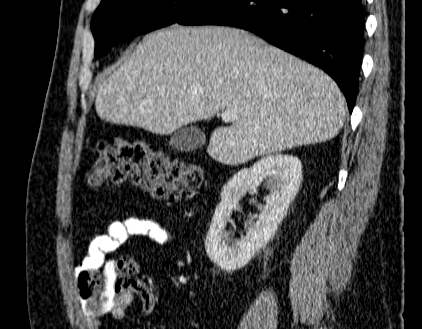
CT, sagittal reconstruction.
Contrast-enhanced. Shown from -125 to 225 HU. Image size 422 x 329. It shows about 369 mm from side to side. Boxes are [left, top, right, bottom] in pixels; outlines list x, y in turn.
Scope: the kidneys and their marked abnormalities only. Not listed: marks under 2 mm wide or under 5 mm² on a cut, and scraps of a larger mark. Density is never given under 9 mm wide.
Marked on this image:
Right kidney tissue: outline [277, 154, 292, 154, 301, 163, 301, 182, 296, 191, 292, 204, 282, 221, 280, 222, 272, 240, 267, 245, 255, 254, 244, 267, 241, 267, 235, 271, 223, 271, 215, 264, 205, 250, 206, 234, 211, 225, 215, 209, 221, 201, 221, 192, 223, 191, 224, 187, 226, 186, 229, 180, 233, 177, 233, 175, 235, 175, 239, 171, 242, 171, 244, 168, 251, 168, 255, 163, 262, 158, 268, 158, 270, 156, 275, 156].